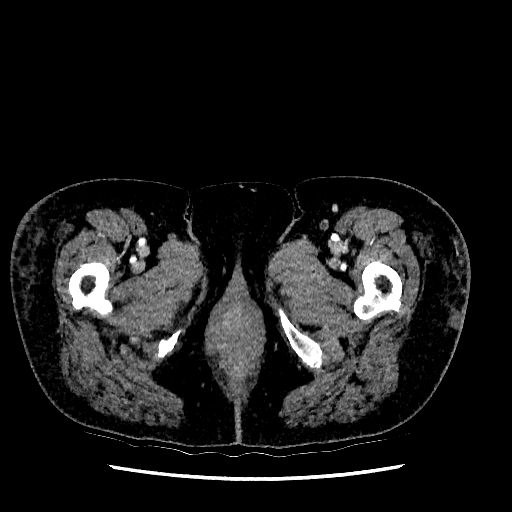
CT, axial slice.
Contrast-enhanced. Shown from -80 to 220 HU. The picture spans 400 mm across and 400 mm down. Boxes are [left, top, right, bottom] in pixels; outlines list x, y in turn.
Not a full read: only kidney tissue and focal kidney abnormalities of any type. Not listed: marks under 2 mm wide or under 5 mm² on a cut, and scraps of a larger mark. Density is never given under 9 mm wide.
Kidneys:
This slice is roughly 19 cm below the level of the kidneys and shows no kidney.